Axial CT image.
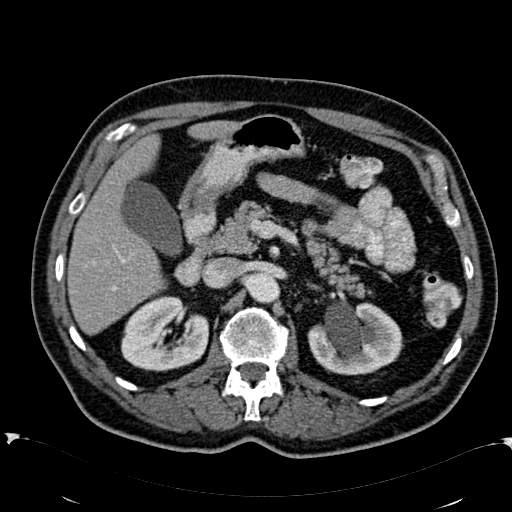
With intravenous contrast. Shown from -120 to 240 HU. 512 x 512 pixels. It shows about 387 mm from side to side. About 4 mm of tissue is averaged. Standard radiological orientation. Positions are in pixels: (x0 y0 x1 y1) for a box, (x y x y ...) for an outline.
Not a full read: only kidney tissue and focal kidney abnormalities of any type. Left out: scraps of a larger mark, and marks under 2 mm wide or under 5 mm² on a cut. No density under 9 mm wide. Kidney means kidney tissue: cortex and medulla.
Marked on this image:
Right kidney tissue: outline (171 297 178 298 180 300 182 304 181 311 176 315 176 317 171 322 164 326 159 334 158 339 152 344 152 347 154 349 171 350 183 344 186 339 186 336 189 334 192 328 192 319 194 316 197 316 203 317 208 323 209 340 204 353 197 361 182 366 180 368 168 371 152 371 148 369 147 370 132 365 122 357 120 350 121 339 124 334 127 322 131 316 143 306 161 298), at the level of its middle third. Left kidney tissue: outline (359 304 375 305 374 306 376 308 387 315 397 325 402 337 400 350 397 356 390 363 374 372 355 375 333 372 321 365 315 358 311 349 310 334 316 328 326 328 328 333 329 345 339 356 343 357 349 354 357 353 369 337 369 331 367 326 357 315 357 310 359 308 357 306 359 306), at the level of its middle third.
No focal lesion is recorded in either kidney on this cut.